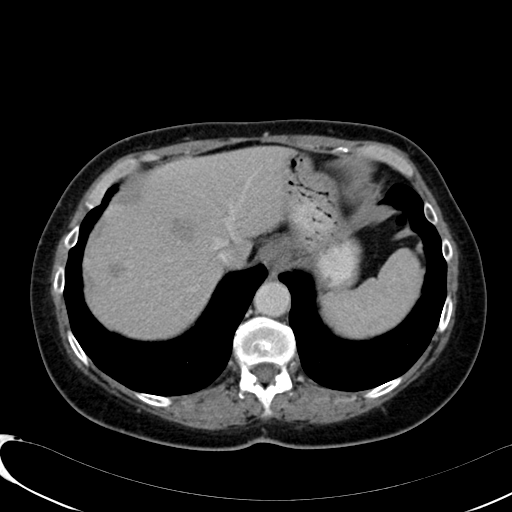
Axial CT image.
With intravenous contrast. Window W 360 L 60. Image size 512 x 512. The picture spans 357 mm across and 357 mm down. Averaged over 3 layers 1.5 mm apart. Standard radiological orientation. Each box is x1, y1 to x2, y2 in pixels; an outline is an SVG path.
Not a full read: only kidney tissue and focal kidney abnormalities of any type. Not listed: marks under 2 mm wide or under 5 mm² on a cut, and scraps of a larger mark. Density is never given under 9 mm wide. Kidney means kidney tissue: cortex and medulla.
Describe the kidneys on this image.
This slice is about 3 cm above the level of the kidneys and shows no kidney.